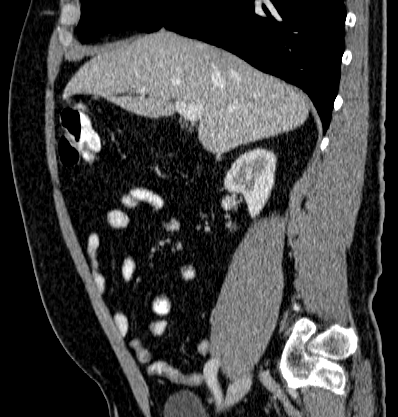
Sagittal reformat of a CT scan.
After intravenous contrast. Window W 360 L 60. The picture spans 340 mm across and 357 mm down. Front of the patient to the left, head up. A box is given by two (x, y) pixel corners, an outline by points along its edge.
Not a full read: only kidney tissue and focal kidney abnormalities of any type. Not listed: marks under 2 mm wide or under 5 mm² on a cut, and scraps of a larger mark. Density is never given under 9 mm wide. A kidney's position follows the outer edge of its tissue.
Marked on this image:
Right kidney (223, 145)-(277, 218).
No abnormality is recorded in the right kidney on this cut.